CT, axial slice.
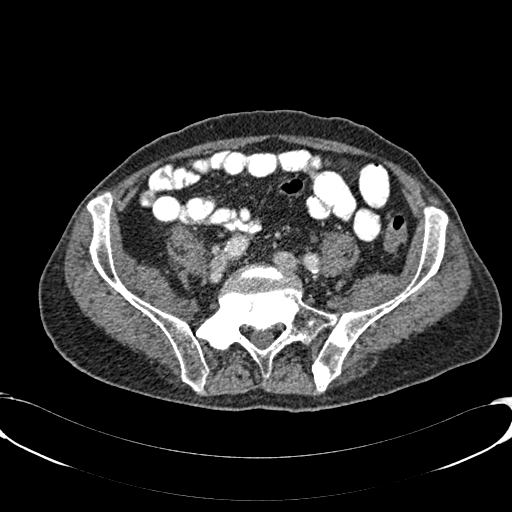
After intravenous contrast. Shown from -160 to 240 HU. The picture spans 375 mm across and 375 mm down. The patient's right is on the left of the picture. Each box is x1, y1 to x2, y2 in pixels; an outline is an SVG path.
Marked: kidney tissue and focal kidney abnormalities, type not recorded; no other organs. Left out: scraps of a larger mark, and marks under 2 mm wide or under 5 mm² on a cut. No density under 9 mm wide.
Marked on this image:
The slice lies below the level of the kidneys, by about 7 cm; no kidney tissue is cut.